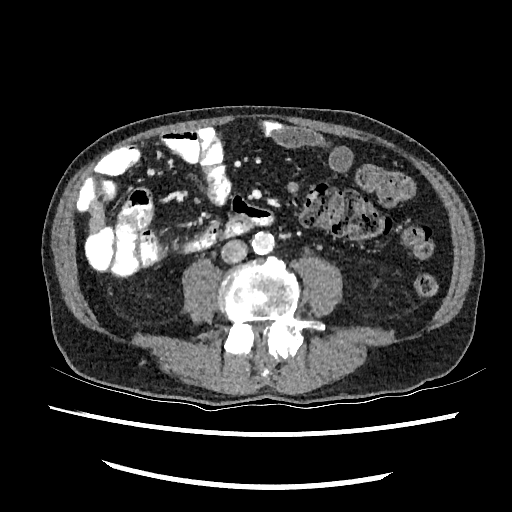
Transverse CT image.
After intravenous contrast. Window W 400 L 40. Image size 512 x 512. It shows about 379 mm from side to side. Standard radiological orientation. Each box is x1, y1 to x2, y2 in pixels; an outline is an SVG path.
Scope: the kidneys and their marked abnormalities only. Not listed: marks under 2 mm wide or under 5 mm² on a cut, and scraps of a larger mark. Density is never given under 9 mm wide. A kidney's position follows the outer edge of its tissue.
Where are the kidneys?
The slice lies below the level of the kidneys, by less than 3 cm; no kidney tissue is cut.
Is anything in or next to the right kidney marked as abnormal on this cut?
No.
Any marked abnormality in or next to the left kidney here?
No.